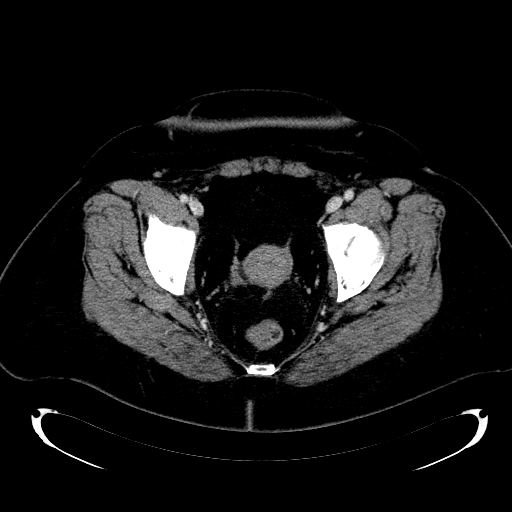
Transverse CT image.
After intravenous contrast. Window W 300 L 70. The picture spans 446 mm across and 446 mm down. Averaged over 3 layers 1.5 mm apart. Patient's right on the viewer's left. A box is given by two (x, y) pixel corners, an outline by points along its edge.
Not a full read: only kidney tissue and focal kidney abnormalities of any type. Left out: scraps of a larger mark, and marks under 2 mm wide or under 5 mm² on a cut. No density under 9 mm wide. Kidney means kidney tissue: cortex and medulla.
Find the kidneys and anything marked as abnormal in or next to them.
This slice is roughly 13 cm below the level of the kidneys and shows no kidney.